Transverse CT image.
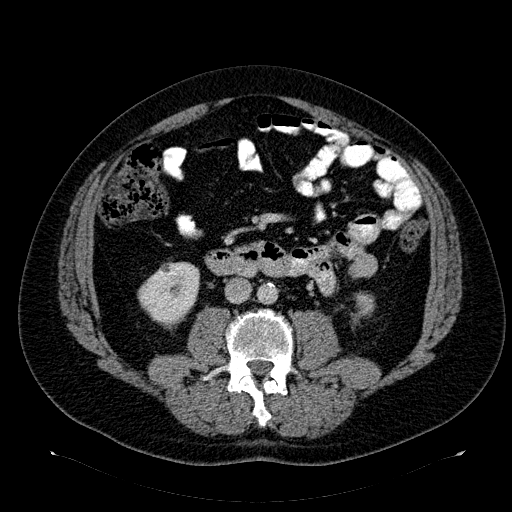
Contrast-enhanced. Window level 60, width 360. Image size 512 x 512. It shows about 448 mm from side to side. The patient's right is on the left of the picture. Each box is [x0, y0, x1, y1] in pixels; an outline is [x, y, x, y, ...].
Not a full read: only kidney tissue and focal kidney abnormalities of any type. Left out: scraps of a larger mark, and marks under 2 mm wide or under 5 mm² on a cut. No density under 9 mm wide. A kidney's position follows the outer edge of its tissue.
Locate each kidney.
Right kidney tissue: outline [177, 262, 190, 263, 198, 271, 199, 291, 193, 305, 181, 319, 174, 323, 161, 322, 154, 319, 151, 313, 144, 305, 140, 297, 140, 290, 155, 273, 160, 270, 166, 273, 168, 273, 170, 271, 171, 265], at the level of its lower pole. The left renal parenchyma is at [355, 295, 373, 316]; the slice crosses its lower pole.
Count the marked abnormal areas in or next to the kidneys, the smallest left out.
One.
- Focal lesion of the right kidney, anterior part, 11 mm, at [159, 261, 173, 274]; about 25 HU inside, hypodense to the adjacent parenchyma (135 HU).
No focal lesion is recorded in the left kidney on this cut.